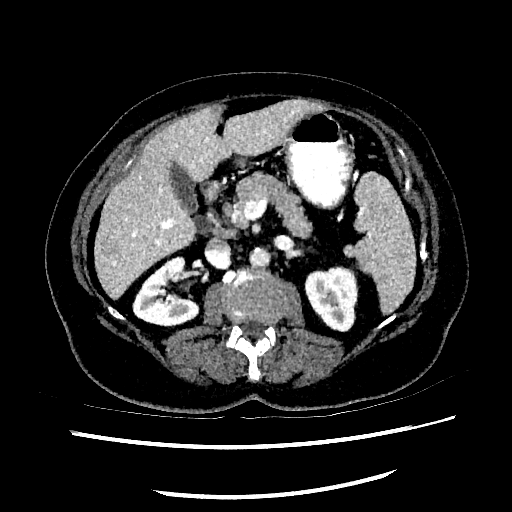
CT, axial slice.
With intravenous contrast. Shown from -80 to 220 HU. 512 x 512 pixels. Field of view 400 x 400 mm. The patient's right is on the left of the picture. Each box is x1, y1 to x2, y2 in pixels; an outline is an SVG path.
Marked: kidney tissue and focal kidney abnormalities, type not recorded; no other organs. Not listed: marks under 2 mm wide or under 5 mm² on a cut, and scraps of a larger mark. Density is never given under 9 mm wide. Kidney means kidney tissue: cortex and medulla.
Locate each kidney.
Right kidney tissue: x1=131 y1=255 x2=200 y2=327; the slice crosses its mid portion. The left renal parenchyma is at x1=303 y1=265 x2=360 y2=333, at the level of its upper pole.
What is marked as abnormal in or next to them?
No focal lesion is recorded in either kidney on this cut.